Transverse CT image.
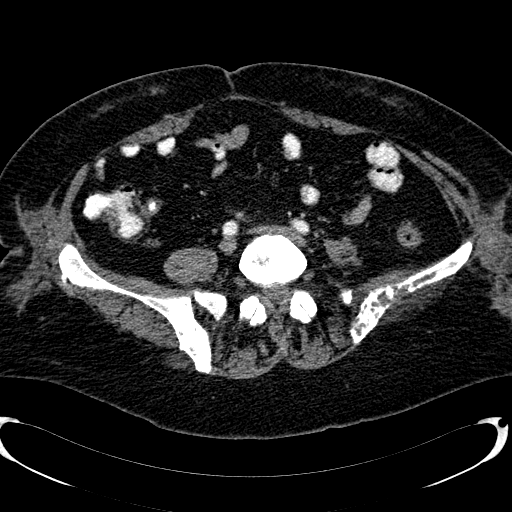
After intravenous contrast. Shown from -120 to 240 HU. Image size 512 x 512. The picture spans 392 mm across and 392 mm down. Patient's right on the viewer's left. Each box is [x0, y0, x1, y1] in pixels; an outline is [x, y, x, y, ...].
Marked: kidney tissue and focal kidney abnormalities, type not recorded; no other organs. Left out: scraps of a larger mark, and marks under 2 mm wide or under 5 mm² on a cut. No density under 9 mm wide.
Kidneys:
No kidney is on this slice, which lies about 6 cm below the level of the kidneys.